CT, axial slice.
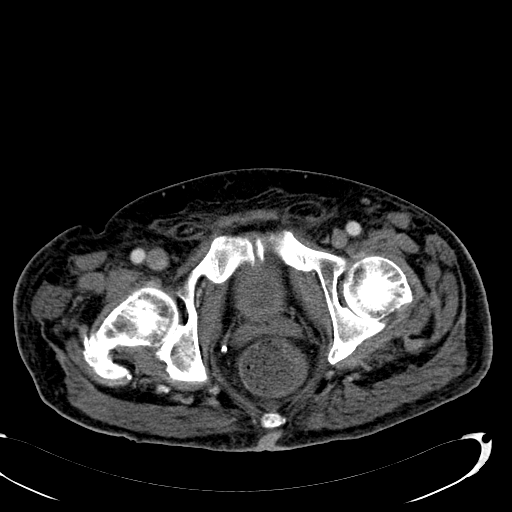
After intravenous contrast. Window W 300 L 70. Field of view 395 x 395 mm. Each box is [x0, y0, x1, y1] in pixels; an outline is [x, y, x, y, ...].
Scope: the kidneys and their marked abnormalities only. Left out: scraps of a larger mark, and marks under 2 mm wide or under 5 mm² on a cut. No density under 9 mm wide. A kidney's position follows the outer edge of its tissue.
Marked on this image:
This slice is about 13 cm below the level of the kidneys and shows no kidney.